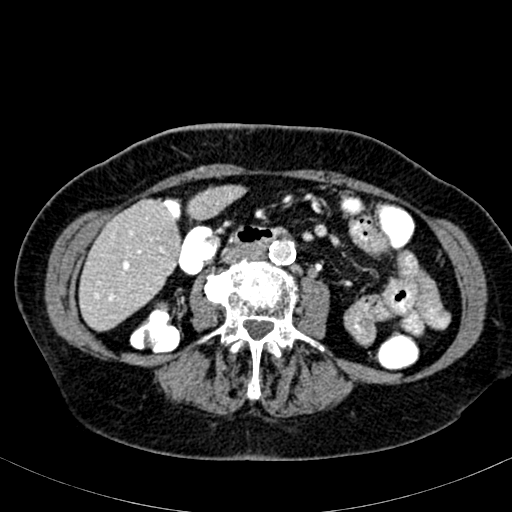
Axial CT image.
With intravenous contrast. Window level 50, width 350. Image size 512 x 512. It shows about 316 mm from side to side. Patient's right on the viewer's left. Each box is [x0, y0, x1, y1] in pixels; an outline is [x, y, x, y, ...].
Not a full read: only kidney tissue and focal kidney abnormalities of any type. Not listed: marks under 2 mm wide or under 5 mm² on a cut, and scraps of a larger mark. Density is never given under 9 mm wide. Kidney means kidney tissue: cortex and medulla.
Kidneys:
This slice is less than 3 cm below the level of the kidneys and shows no kidney.